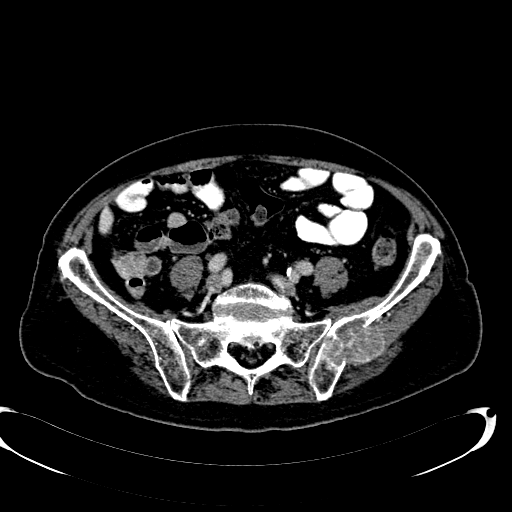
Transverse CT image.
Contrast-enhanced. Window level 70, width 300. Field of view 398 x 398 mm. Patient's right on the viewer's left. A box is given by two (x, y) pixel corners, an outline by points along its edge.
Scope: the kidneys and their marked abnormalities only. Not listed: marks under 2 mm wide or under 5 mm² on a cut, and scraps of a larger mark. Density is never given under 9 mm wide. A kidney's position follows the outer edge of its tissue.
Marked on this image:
The slice lies below the level of the kidneys, by about 8 cm; no kidney tissue is cut.